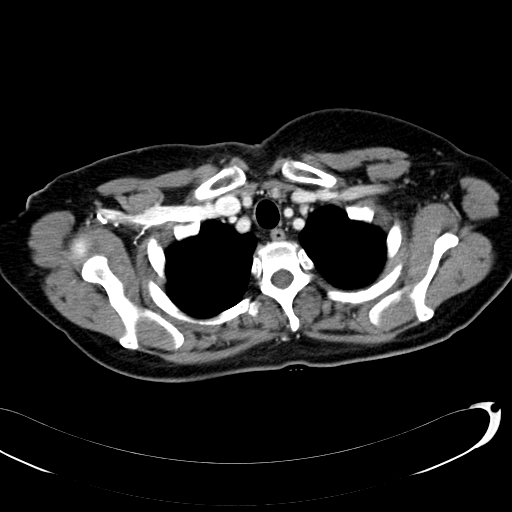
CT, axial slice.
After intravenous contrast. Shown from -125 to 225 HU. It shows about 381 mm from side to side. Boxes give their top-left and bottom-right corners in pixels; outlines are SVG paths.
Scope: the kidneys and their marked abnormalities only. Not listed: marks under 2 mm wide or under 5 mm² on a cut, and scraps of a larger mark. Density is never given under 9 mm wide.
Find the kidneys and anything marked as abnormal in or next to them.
This slice is about 25 cm above the level of the kidneys and shows no kidney.